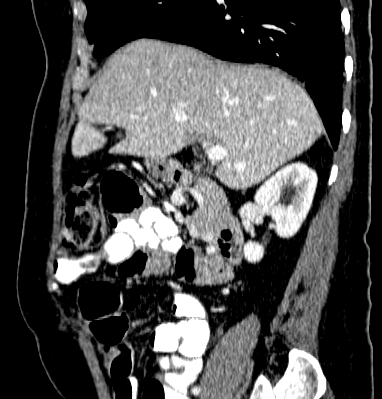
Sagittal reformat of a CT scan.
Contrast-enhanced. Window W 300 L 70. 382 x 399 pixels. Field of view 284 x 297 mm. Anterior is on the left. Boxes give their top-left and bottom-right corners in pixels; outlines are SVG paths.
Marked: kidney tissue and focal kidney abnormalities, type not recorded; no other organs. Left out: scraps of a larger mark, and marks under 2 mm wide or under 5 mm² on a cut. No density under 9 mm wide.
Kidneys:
Right kidney tissue: in two parts, outline M250 240L261 244L264 248V253L262 255L261 259L256 262L249 260L248 257L245 254L246 245L250 242L249 241Z and outline M294 161H302L310 169L314 171L318 175V183L315 189V195L309 207V212L305 217V220L301 225L299 231L290 238H281L277 235V232L273 227L275 221L271 215L261 208H259L254 199L258 190L269 179H271L274 175L282 171L285 167H287L290 163Z.
No focal abnormality is marked in the right kidney on this image.